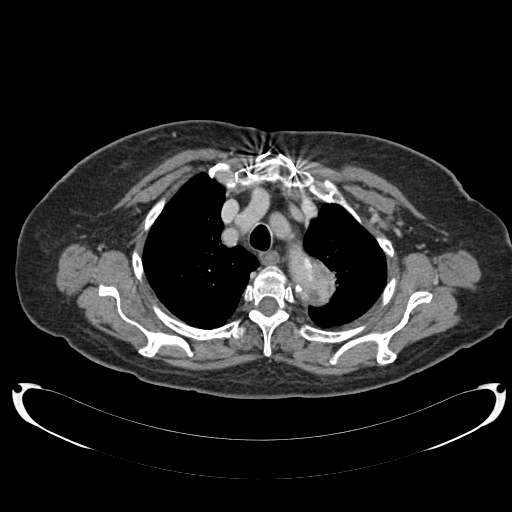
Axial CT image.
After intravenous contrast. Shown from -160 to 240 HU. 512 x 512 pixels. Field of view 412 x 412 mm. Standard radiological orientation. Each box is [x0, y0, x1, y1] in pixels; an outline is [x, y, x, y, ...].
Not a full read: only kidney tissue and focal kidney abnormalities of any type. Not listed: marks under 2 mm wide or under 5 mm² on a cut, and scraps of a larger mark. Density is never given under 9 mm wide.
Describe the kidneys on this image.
This slice is roughly 21 cm above the level of the kidneys and shows no kidney.